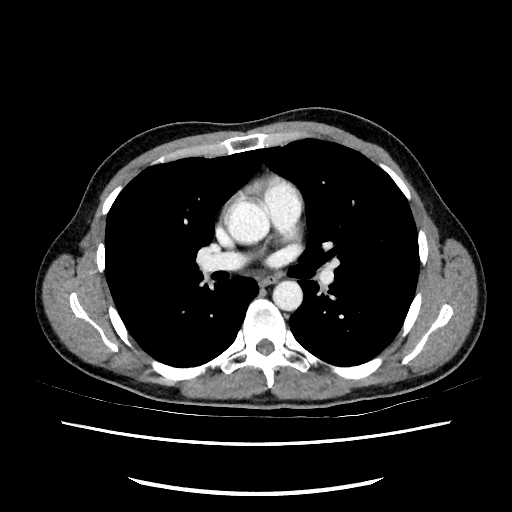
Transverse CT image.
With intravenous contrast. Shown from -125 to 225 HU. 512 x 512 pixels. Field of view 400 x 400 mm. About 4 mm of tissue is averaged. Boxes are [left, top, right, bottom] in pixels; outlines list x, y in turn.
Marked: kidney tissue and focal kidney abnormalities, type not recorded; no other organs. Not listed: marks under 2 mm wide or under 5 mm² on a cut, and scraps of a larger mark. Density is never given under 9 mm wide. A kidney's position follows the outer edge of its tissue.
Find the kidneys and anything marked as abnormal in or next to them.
This slice is roughly 16 cm above the level of the kidneys and shows no kidney.